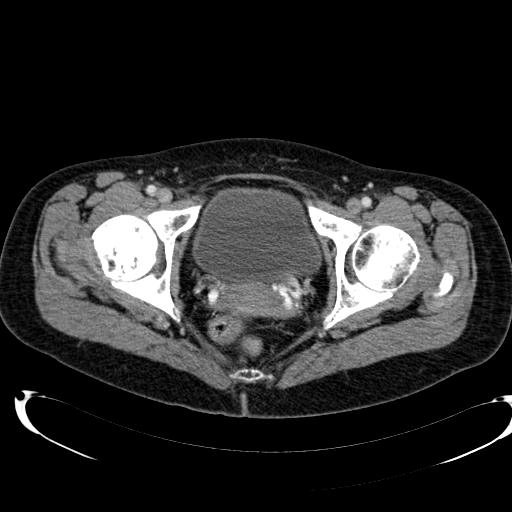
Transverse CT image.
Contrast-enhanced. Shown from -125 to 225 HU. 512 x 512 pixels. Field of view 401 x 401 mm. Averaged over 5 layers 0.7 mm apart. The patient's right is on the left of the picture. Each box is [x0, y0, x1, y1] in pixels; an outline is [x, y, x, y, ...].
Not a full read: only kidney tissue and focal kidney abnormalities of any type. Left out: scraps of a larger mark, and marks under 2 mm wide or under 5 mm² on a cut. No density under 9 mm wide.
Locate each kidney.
The slice lies below the level of the kidneys, by roughly 14 cm; no kidney tissue is cut.
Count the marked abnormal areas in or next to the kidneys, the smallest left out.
None.